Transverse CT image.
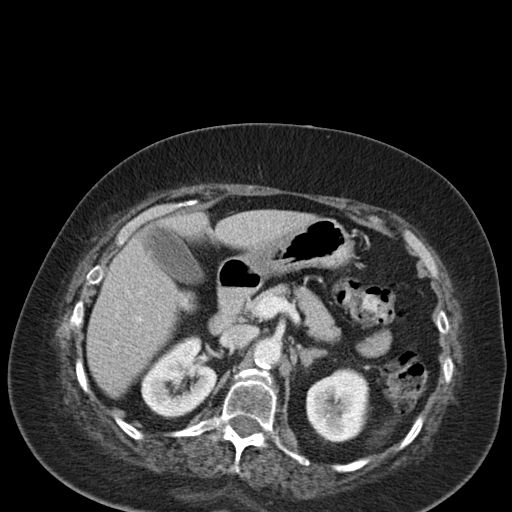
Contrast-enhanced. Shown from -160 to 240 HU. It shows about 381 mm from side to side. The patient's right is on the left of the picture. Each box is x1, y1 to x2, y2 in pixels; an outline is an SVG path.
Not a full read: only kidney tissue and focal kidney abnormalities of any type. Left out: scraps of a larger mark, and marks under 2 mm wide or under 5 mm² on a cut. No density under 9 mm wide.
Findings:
Right kidney tissue: x1=140 y1=338 x2=218 y2=420, at the level of its upper third. Left kidney tissue: x1=304 y1=369 x2=369 y2=444, at the level of its upper third.
No lesion is recorded in either kidney on this cut.